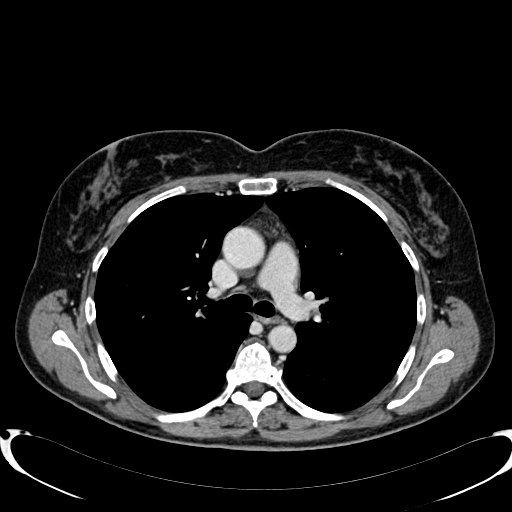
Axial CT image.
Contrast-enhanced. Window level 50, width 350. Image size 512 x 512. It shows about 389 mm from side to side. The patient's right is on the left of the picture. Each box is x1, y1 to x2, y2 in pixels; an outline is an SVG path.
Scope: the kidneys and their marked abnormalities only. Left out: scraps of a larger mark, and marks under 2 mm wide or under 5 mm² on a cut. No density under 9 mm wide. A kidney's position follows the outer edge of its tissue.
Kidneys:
No kidney is on this slice, which lies about 15 cm above the level of the kidneys.